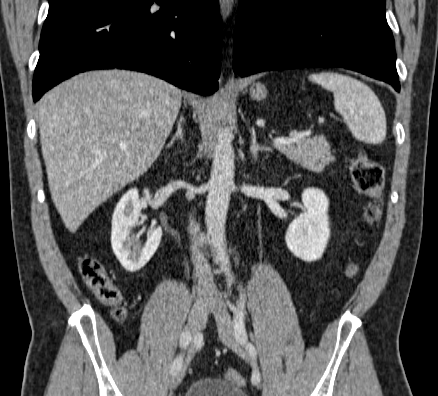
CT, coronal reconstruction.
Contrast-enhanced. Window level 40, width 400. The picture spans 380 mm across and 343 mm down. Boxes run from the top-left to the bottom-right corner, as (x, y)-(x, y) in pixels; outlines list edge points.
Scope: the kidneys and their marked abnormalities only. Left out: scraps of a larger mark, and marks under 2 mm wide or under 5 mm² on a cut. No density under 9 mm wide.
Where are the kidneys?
Right kidney (109, 186)-(164, 274). Left kidney (283, 187)-(333, 263).
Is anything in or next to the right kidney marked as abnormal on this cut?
No. No focal abnormality is marked in the right kidney on this image.
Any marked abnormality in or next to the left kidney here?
No. The left kidney shows no marked focal abnormality here.